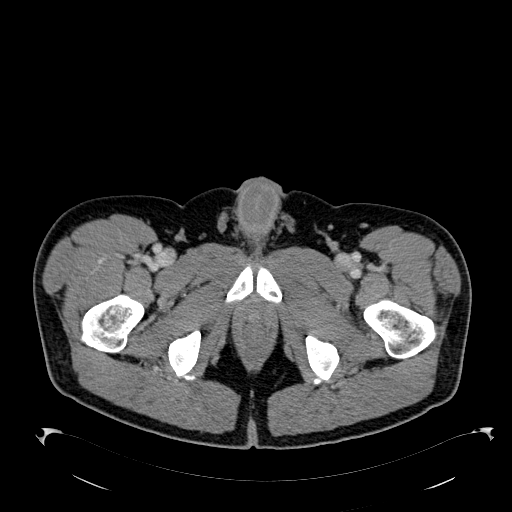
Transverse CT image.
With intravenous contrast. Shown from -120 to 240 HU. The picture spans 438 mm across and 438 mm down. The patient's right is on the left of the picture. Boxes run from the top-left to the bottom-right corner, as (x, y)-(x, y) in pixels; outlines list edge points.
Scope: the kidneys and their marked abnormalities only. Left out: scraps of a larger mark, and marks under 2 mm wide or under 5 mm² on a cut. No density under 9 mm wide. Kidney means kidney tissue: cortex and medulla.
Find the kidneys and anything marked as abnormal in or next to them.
This slice is roughly 20 cm below the level of the kidneys and shows no kidney.